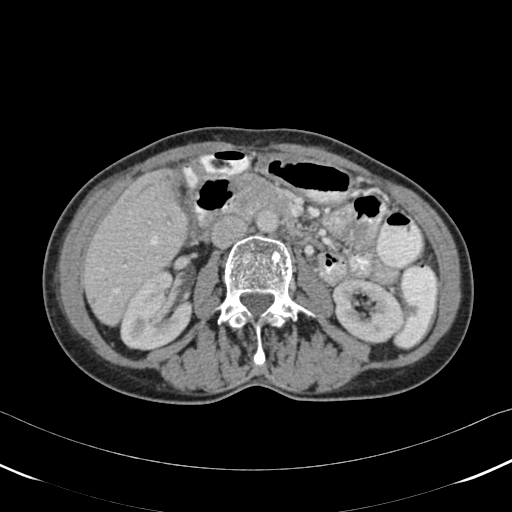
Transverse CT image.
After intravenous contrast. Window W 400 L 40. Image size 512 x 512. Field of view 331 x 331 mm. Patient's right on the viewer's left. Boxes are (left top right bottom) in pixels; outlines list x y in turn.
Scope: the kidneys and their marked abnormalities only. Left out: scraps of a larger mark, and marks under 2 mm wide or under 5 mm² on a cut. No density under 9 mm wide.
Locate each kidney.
The right renal parenchyma is at (119 270 194 352); the slice crosses its interpolar region. Left kidney (332 278 404 345).
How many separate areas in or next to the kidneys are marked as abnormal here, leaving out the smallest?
None to list on this cut.
The left kidney shows no marked focal lesion here.